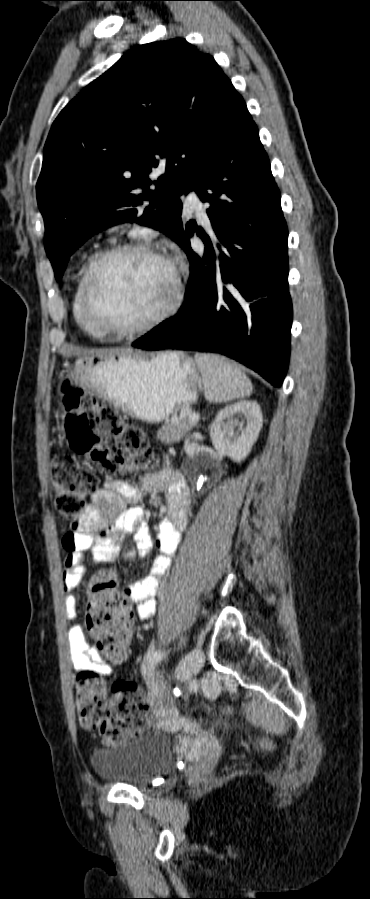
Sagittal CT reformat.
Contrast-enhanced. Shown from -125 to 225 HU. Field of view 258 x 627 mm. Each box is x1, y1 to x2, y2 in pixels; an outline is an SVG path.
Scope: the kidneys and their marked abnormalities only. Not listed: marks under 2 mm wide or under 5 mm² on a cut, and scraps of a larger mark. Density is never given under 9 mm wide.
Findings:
Left kidney tissue: x1=208 y1=398 x2=265 y2=465.
The left kidney shows no marked focal lesion here.